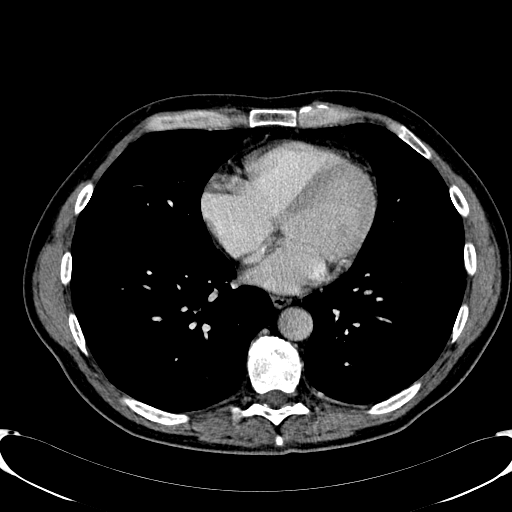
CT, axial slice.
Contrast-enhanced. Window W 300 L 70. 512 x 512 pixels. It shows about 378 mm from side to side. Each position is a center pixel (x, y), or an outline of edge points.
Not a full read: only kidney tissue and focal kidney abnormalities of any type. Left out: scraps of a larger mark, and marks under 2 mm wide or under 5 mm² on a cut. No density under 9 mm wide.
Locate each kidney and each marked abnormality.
No kidney is on this slice, which lies about 10 cm above the level of the kidney.